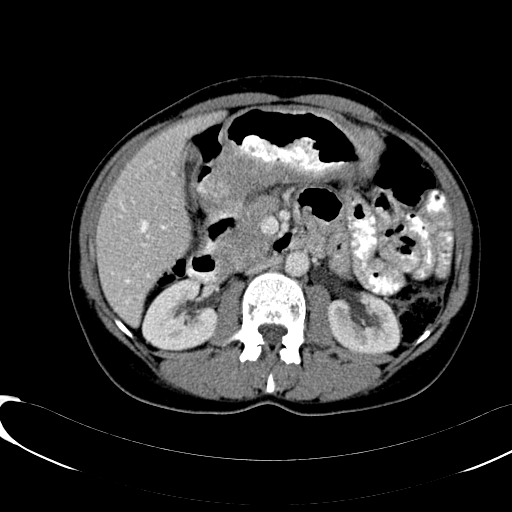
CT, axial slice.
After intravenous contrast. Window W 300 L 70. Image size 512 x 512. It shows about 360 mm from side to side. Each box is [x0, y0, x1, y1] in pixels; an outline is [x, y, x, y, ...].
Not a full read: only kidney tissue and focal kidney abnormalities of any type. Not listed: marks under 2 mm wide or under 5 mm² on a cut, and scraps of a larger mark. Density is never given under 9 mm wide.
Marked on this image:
Right kidney [140, 278, 218, 352]; the slice crosses its mid portion. The left renal parenchyma is at [327, 291, 402, 357].
No focal abnormality is marked in either kidney on this image.